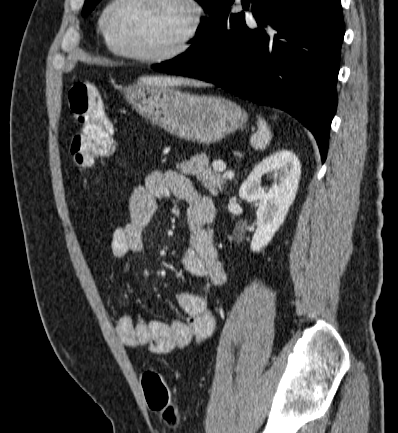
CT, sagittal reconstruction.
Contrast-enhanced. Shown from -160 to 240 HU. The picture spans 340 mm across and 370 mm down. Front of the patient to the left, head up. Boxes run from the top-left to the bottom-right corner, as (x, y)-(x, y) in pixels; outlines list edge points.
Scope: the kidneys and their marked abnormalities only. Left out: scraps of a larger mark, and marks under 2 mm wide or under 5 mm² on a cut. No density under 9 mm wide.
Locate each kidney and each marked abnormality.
Left kidney (238, 147)-(302, 253).
No abnormality is recorded in the left kidney on this cut.